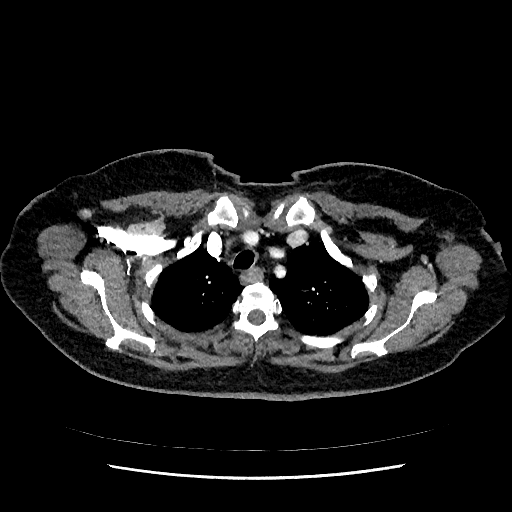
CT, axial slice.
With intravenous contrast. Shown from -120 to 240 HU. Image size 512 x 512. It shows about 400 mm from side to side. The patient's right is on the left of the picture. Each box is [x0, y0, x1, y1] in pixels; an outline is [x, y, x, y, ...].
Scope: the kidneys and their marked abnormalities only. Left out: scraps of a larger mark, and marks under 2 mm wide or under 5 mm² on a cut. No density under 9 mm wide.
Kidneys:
The slice lies above the level of the kidneys, by about 18 cm; no kidney tissue is cut.